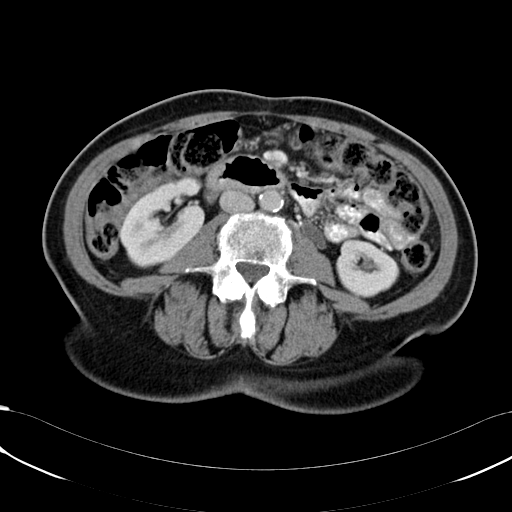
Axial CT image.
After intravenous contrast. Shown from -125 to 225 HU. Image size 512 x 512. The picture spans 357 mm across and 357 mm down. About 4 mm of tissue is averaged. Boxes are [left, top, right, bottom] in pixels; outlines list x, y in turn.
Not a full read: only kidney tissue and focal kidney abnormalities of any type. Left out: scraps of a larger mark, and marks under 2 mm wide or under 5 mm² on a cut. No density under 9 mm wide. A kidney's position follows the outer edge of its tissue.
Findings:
Right kidney [118, 177, 206, 267], cut through its mid portion. Left kidney tissue: [335, 238, 401, 299].
No focal abnormality is marked in either kidney on this image.